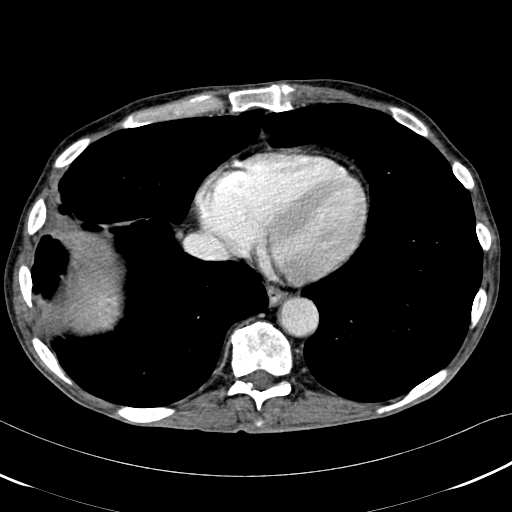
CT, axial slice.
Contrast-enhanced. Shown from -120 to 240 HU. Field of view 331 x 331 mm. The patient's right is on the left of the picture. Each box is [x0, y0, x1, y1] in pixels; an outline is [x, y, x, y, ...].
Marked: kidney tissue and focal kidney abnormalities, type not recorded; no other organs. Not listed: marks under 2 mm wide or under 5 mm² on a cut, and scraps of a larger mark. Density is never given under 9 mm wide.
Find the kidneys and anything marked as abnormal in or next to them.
This slice is about 4 cm above the level of the kidneys and shows no kidney.